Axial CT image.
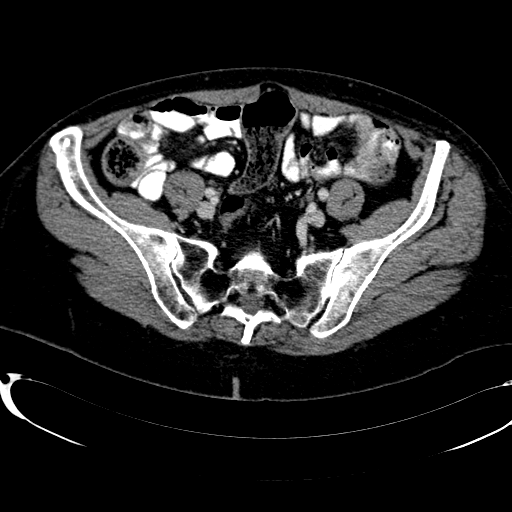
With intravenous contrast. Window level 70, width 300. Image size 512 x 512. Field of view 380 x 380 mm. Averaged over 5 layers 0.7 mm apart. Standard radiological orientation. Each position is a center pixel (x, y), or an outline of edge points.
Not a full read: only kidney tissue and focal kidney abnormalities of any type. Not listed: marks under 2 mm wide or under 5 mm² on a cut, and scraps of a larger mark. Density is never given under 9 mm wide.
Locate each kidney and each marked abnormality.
The slice lies below the level of the kidneys, by about 5 cm; no kidney tissue is cut.